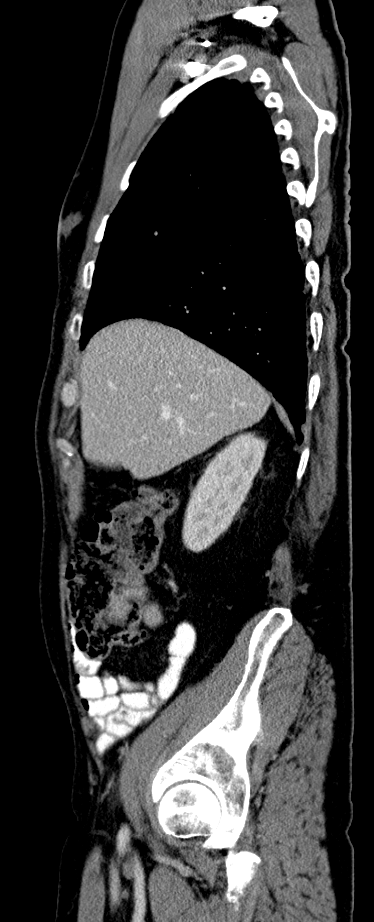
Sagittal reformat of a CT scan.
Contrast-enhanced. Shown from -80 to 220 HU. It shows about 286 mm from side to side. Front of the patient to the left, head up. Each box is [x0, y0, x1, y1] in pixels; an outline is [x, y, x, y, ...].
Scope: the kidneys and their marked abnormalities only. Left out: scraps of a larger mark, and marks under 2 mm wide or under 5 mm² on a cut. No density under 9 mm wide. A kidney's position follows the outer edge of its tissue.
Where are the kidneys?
The right renal parenchyma is at [181, 431, 268, 554].
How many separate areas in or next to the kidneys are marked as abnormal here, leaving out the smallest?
None.
The right kidney shows no marked focal lesion here.